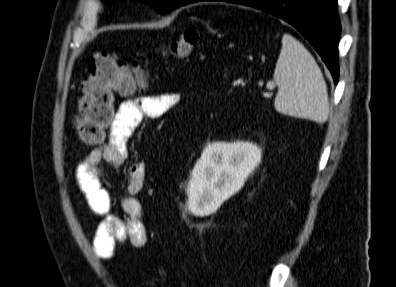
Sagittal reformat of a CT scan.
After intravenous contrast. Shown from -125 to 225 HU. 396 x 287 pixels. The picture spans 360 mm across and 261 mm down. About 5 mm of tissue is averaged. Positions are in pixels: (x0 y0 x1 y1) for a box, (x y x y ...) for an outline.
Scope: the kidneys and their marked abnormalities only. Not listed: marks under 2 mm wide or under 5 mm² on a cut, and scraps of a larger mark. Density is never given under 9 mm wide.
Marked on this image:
Left kidney (183 139 265 218).
The left kidney shows no marked abnormality here.